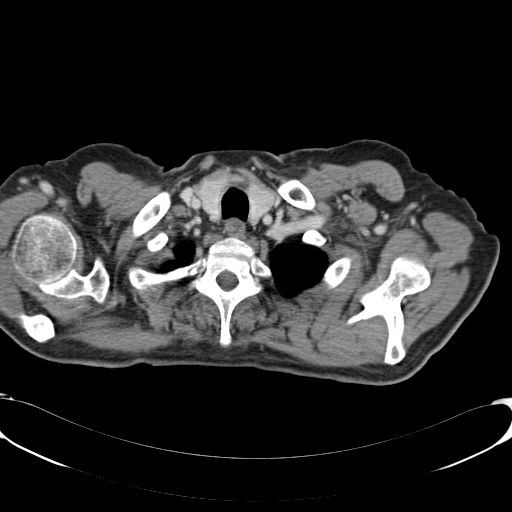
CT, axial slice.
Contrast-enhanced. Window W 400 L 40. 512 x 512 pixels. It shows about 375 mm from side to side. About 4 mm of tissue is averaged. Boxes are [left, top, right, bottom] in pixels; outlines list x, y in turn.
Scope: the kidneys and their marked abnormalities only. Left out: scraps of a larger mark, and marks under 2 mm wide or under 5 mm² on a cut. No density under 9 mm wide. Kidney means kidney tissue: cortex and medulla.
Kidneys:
The slice lies above the level of the kidneys, by roughly 26 cm; no kidney tissue is cut.